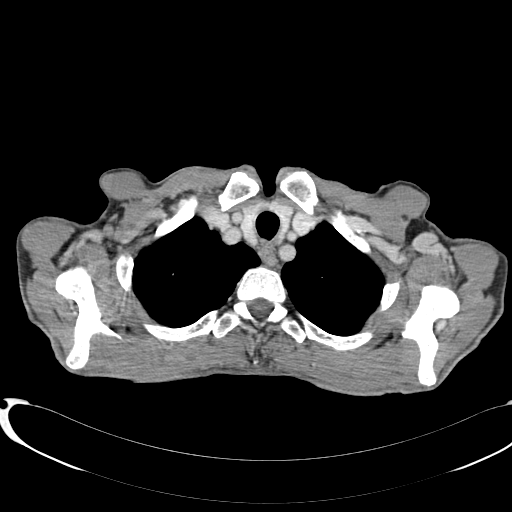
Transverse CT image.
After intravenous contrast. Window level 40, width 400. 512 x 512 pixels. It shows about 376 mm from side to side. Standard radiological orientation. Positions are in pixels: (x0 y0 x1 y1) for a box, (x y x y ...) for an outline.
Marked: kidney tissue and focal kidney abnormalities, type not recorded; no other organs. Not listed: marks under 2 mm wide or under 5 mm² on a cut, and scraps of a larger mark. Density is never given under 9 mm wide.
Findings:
No kidney is on this slice, which lies about 24 cm above the level of the kidneys.